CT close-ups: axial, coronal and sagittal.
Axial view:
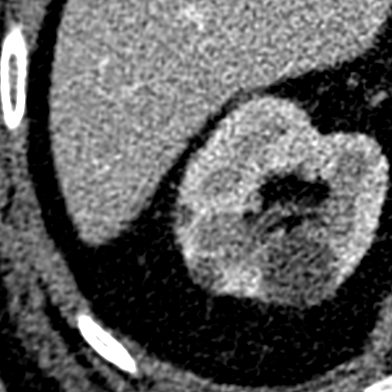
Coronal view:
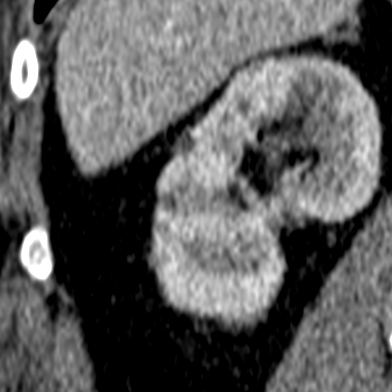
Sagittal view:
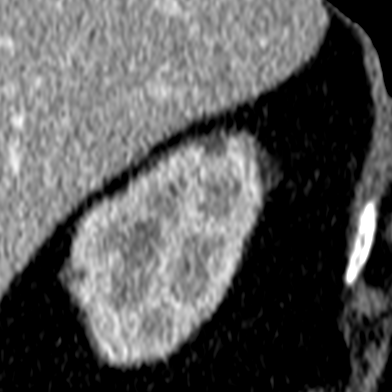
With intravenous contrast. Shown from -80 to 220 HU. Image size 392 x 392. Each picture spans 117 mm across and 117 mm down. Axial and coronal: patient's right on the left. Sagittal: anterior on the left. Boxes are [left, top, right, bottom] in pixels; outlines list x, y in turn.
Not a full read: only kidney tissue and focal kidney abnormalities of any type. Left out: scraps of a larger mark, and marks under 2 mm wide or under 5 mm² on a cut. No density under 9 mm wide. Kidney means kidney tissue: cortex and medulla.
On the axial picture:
Right kidney tissue: outline [256, 101, 289, 101, 294, 106, 297, 106, 308, 125, 318, 135, 322, 137, 327, 135, 367, 135, 379, 147, 389, 164, 387, 194, 381, 208, 381, 218, 376, 226, 376, 233, 368, 249, 363, 252, 360, 260, 353, 267, 341, 287, 337, 287, 337, 257, 334, 254, 334, 246, 330, 242, 299, 231, 305, 222, 310, 220, 329, 193, 326, 183, 320, 177, 305, 177, 301, 174, 273, 174, 265, 179, 256, 191, 253, 200, 253, 217, 265, 229, 281, 229, 283, 233, 258, 252, 258, 292, 263, 297, 263, 302, 254, 302, 224, 292, 222, 272, 212, 255, 198, 255, 195, 263, 189, 267, 182, 258, 180, 227, 191, 226, 195, 220, 195, 212, 190, 205, 180, 202, 182, 181, 188, 167, 203, 149, 211, 133, 233, 111].
8 by 7 mm focal lesion of the right kidney, lateral part, at [170, 201, 197, 228].
The right kidney has a focal lesion of 13 by 9 mm, posterolateral part, at [188, 253, 226, 296]; average density 30 HU, lower than the kidney tissue beside it (about 90 HU).
The right kidney has a focal lesion of 27 by 25 mm, posterior part, at [256, 227, 339, 312]; about 15 HU inside, hypodense to the adjacent parenchyma (75 HU).
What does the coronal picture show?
Right kidney tissue: outline [280, 60, 331, 61, 338, 66, 349, 67, 353, 74, 368, 88, 381, 130, 380, 174, 369, 203, 362, 207, 347, 222, 321, 222, 303, 212, 292, 212, 279, 220, 276, 239, 280, 276, 268, 306, 264, 313, 255, 321, 241, 326, 228, 326, 199, 316, 186, 304, 172, 297, 159, 276, 154, 239, 157, 235, 164, 236, 168, 230, 168, 225, 159, 221, 159, 209, 162, 207, 175, 207, 179, 204, 179, 200, 173, 193, 159, 190, 159, 183, 162, 173, 175, 158, 180, 157, 185, 161, 190, 159, 196, 147, 191, 133, 218, 97, 226, 90, 236, 74, 238, 72, 251, 74, 273, 61].
The right kidney has a focal lesion of 6 by 4 mm, lateral part, at [152, 219, 172, 241].
The right kidney has a focal lesion of 7 by 6 mm, lateral interpolar region, at [156, 190, 181, 209].
The right kidney has a focal lesion of 9 by 7 mm, lateral interpolar region, at [171, 130, 199, 163].
Focal lesion of the right kidney, 9 by 6 mm, at [241, 54, 273, 77].
Focal lesion of the right kidney, at [281, 79, 323, 119]; seen only at its margin on this cut.
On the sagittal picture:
Right kidney tissue: outline [230, 139, 250, 143, 264, 153, 258, 164, 258, 168, 260, 177, 267, 183, 267, 190, 260, 204, 255, 223, 240, 249, 233, 275, 224, 286, 201, 324, 181, 343, 153, 359, 126, 363, 109, 361, 84, 314, 73, 285, 86, 279, 83, 268, 69, 267, 72, 239, 79, 224, 96, 204, 108, 199, 117, 192, 128, 190, 130, 183, 135, 177, 156, 165, 168, 154, 181, 147, 196, 143, 203, 149, 203, 153, 207, 157, 217, 160, 223, 155].
- Focal lesion of the right kidney, anterior part, 6 by 5 mm, at [64, 264, 88, 285].
- 9 by 8 mm focal lesion of the right kidney, at [197, 129, 230, 163].
- Focal lesion of the right kidney, at [257, 159, 281, 184]; only its edge is cut here.
Axial [170, 201, 197, 228], coronal [171, 130, 199, 163] and sagittal [197, 129, 230, 163] show the same focal lesion: right kidney, lateral interpolar region, 7 mm wide, 9 mm deep and 9 mm tall on these cuts.